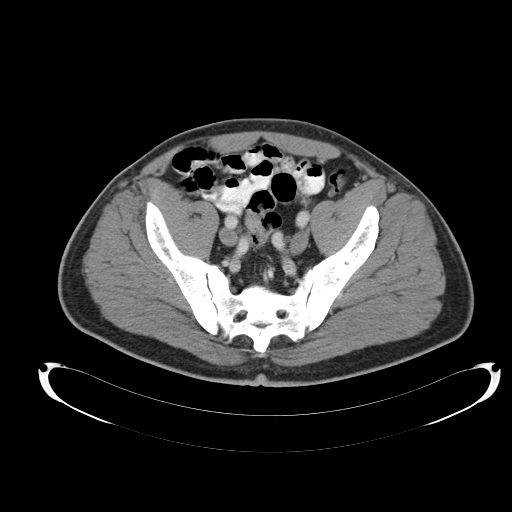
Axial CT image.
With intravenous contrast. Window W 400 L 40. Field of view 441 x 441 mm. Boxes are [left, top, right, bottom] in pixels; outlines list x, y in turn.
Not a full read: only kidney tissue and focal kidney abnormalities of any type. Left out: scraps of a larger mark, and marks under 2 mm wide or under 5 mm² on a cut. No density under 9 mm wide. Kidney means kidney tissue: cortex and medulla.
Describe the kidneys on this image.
No kidney is on this slice, which lies about 11 cm below the level of the kidneys.